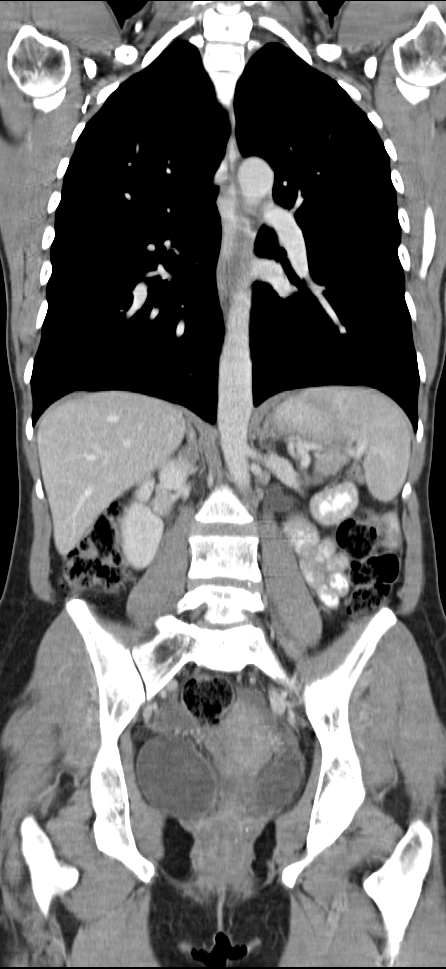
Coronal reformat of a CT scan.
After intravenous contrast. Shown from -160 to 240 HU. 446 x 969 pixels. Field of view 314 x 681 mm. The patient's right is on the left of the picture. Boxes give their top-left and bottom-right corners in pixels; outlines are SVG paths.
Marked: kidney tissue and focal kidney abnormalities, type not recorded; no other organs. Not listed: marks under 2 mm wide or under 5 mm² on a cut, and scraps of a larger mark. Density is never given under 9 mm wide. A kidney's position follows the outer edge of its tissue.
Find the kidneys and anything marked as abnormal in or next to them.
Right kidney tissue: in two parts, outline M147 479H153L155 481V488L143 502L151 510L152 513L161 520L163 530L158 548L151 563L143 569H135L127 562L122 548L124 516L126 510L135 499V493L139 485Z and outline M173 459H180V461L182 463H184L186 467L185 481L183 483V488L180 490H160L157 488L160 483L159 481L160 470L163 465Z. No left kidney on this image.